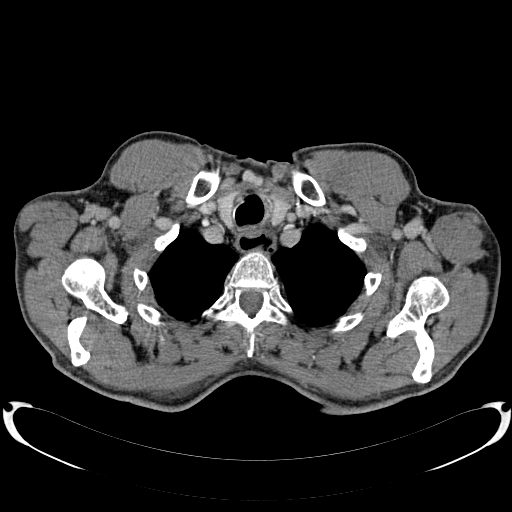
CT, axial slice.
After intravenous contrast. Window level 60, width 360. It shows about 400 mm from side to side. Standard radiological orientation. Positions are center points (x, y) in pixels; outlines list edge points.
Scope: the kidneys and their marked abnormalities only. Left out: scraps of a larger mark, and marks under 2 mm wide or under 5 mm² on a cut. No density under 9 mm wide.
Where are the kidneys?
No kidney is on this slice, which lies about 20 cm above the level of the kidneys.
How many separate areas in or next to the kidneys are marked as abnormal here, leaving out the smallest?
None.